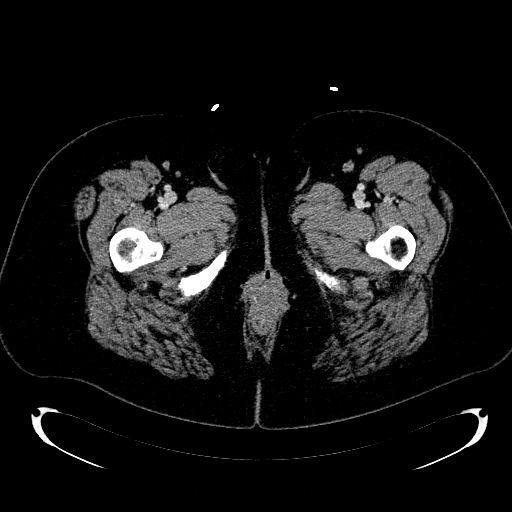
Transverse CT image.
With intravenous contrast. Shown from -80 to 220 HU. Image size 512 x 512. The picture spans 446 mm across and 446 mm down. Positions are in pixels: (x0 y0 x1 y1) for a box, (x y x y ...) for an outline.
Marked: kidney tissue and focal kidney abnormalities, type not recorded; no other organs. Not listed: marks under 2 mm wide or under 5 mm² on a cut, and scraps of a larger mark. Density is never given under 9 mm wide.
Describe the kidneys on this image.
The slice lies below the level of the kidneys, by about 21 cm; no kidney tissue is cut.